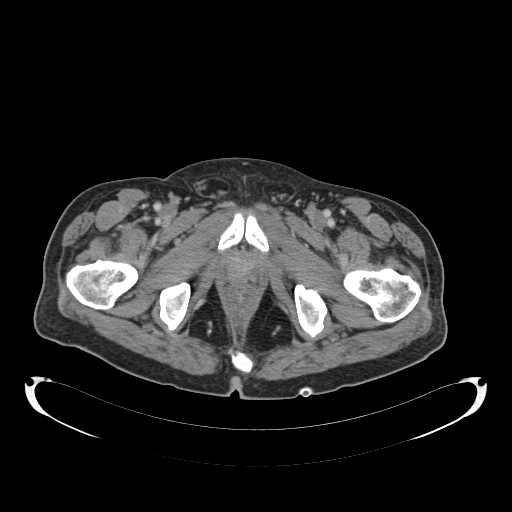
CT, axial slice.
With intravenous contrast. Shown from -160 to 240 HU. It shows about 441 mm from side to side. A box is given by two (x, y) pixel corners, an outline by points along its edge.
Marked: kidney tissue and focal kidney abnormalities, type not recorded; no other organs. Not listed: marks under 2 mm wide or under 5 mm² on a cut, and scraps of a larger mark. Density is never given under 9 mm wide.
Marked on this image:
This slice is about 15 cm below the level of the kidneys and shows no kidney.